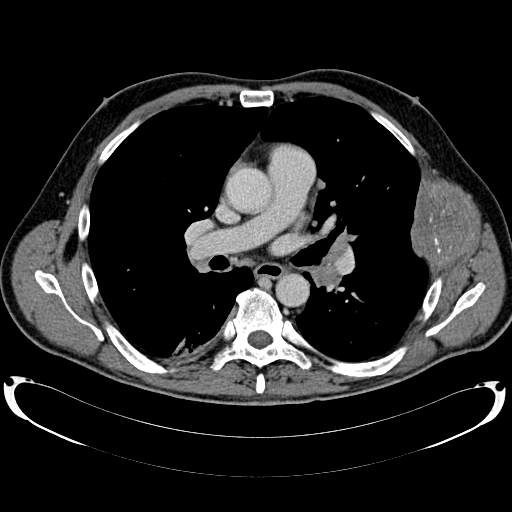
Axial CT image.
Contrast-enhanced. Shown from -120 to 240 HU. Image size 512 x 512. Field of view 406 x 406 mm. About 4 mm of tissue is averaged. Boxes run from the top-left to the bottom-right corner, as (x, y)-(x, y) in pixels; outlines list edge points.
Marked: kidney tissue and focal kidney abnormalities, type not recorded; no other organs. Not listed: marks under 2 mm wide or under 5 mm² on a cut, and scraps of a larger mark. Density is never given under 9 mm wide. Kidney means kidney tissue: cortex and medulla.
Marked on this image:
No kidney is on this slice, which lies about 15 cm above the level of the kidneys.